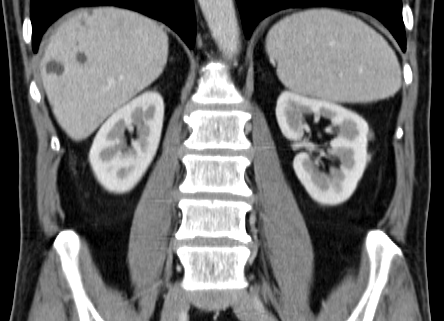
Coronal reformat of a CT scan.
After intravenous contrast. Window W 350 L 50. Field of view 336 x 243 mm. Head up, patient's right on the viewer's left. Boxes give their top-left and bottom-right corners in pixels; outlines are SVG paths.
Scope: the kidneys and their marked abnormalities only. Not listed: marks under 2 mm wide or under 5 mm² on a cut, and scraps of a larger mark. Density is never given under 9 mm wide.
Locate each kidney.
Right kidney tissue: x1=88 y1=87 x2=166 y2=196. Left kidney x1=273 y1=89 x2=371 y2=208.
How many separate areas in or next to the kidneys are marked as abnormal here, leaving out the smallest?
One.
6 by 5 mm focal lesion of the left kidney, lateral mid portion, at x1=366 y1=131 x2=376 y2=141.
No focal abnormality is marked in the right kidney on this image.